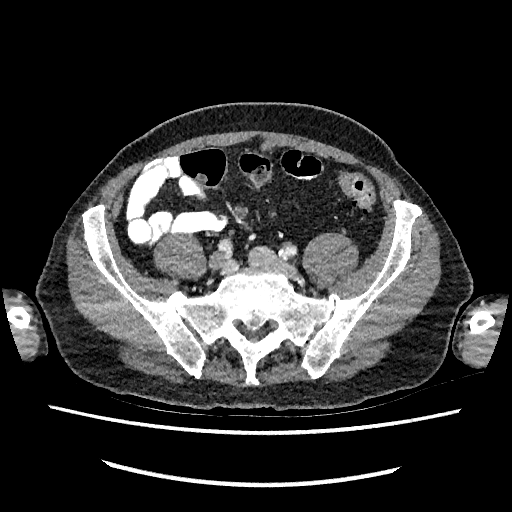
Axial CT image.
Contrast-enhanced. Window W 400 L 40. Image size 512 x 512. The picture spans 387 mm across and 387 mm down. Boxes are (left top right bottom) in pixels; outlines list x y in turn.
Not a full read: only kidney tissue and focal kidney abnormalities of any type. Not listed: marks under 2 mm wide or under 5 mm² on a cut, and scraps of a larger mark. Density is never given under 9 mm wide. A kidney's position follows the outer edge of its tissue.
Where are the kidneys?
This slice is roughly 9 cm below the level of the kidney and shows no kidney.
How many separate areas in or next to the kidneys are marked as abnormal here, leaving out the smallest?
None.